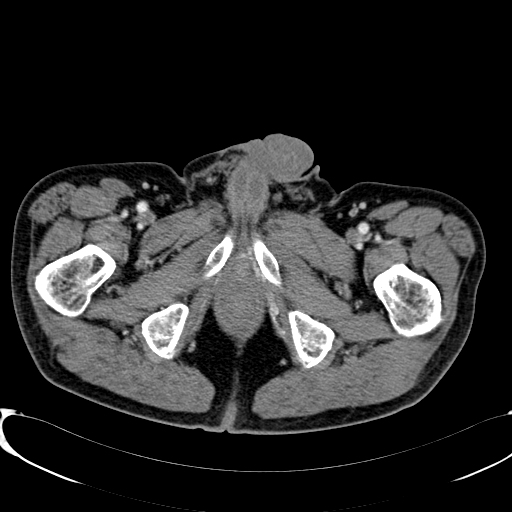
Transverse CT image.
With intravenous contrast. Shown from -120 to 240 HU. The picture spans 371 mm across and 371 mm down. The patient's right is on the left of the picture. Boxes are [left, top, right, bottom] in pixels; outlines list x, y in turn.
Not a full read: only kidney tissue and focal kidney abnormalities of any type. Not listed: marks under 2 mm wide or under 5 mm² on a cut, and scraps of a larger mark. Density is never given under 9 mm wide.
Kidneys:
No kidney is on this slice, which lies roughly 22 cm below the level of the kidneys.